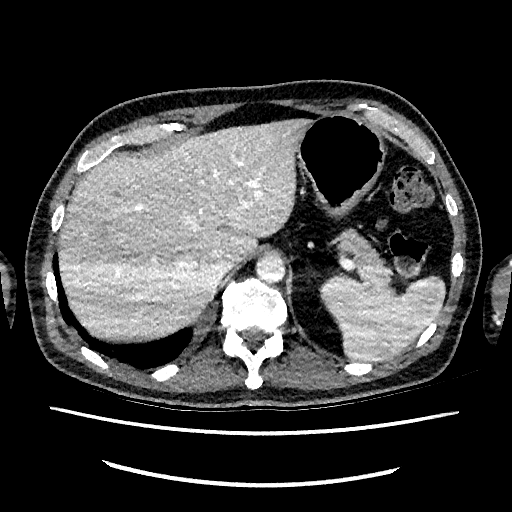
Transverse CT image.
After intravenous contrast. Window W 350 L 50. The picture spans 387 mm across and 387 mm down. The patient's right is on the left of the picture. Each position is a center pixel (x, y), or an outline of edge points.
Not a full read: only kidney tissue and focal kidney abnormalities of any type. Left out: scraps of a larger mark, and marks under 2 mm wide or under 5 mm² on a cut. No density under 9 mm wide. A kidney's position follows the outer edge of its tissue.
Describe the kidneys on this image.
The slice lies above the level of the kidney, by less than 3 cm; no kidney tissue is cut.